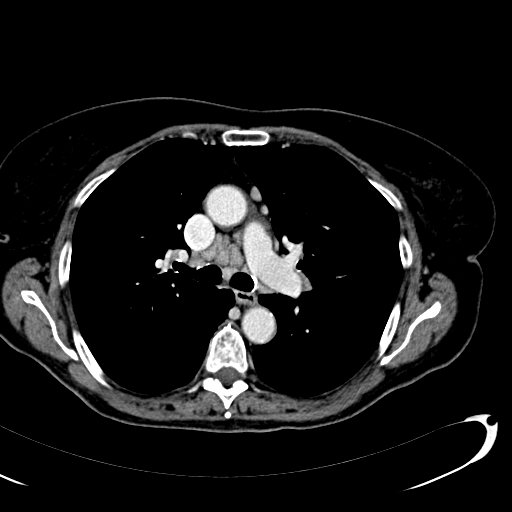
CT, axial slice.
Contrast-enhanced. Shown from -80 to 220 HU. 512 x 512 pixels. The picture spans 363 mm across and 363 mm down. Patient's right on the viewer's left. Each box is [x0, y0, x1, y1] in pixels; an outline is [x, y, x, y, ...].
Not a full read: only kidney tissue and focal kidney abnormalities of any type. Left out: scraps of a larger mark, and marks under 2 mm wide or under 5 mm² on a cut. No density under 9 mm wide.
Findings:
The slice lies above the level of the kidneys, by roughly 16 cm; no kidney tissue is cut.